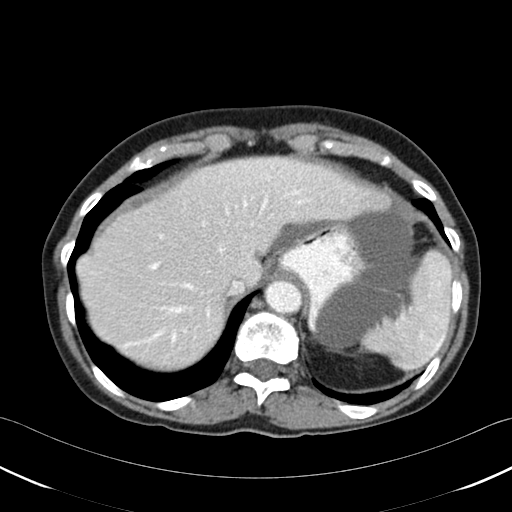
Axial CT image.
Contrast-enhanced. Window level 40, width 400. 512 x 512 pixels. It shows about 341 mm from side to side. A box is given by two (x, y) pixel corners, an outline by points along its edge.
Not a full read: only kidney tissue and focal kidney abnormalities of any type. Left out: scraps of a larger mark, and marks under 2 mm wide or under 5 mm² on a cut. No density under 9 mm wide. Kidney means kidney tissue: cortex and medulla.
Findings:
No kidney is on this slice, which lies less than 3 cm above the level of the kidneys.